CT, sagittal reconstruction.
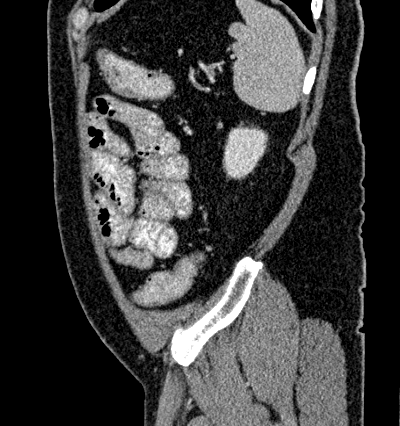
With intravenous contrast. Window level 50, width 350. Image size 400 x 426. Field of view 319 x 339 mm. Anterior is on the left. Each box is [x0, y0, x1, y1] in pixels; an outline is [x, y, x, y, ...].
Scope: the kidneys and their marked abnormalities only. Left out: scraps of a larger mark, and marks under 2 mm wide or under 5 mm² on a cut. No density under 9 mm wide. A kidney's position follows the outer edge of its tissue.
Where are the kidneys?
Left kidney tissue: [222, 125, 269, 180].
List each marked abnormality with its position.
The left kidney shows no marked focal abnormality here.